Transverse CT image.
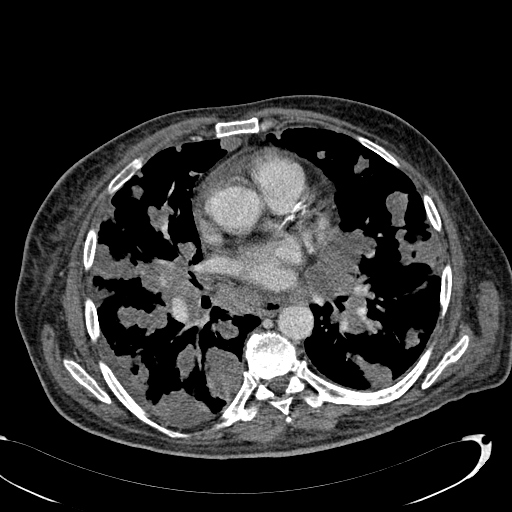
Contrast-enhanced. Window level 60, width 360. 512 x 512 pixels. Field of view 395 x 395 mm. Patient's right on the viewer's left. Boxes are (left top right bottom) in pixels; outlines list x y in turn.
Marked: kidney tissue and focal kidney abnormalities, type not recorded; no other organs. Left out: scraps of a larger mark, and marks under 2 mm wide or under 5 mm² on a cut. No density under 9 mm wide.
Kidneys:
No kidney is on this slice, which lies about 11 cm above the level of the kidneys.